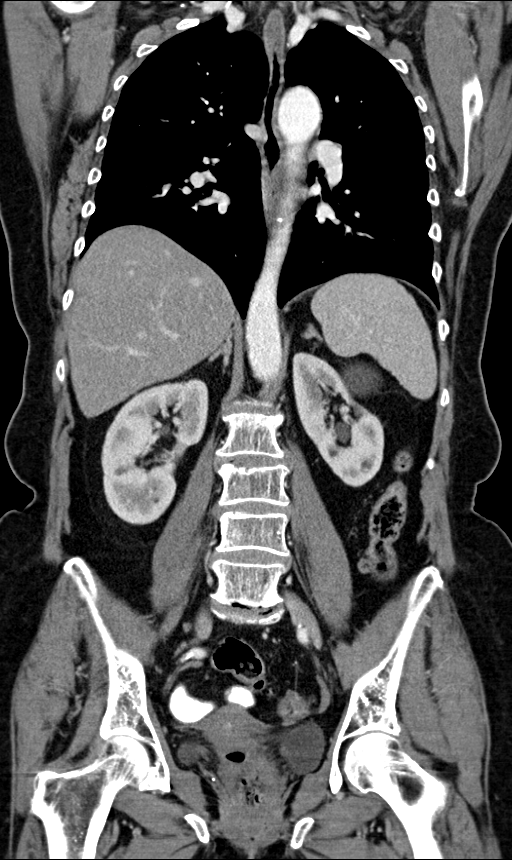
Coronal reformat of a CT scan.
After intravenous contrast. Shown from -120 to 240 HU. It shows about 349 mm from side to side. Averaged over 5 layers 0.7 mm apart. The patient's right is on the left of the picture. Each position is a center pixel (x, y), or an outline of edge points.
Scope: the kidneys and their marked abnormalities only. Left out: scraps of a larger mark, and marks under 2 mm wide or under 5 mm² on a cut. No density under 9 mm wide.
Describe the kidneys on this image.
Right kidney tissue: outline (189, 380) (201, 380) (204, 382) (207, 388) (208, 415) (205, 430) (198, 443) (186, 448) (180, 455) (176, 456) (173, 460) (174, 468) (172, 473) (176, 483) (176, 489) (172, 501) (163, 514) (157, 520) (149, 524) (136, 525) (127, 522) (120, 518) (111, 508) (103, 485) (104, 476) (101, 464) (101, 454) (106, 441) (106, 434) (122, 408) (136, 395) (161, 385) (182, 383). Left kidney tissue: outline (300, 354) (316, 357) (327, 363) (342, 378) (346, 387) (354, 393) (353, 396) (355, 400) (366, 407) (372, 414) (376, 416) (382, 426) (384, 435) (384, 448) (383, 460) (380, 469) (371, 480) (362, 486) (349, 486) (344, 483) (333, 472) (330, 466) (321, 455) (316, 444) (305, 431) (300, 421) (298, 411) (296, 408) (296, 400) (293, 388) (293, 358).
[{"finding": "abnormality", "kidney": "right", "site": "lateral part", "size": "9 by 5 mm", "location": "center (120, 472)"},
{"finding": "abnormality", "kidney": "right", "notes": "smaller than 5 mm in this plane", "location": "center (156, 501)"},
{"finding": "abnormality", "kidney": "left", "site": "medial part", "size": "8 by 6 mm", "location": "center (332, 452)"},
{"finding": "abnormality", "kidney": "left", "site": "lateral part", "size": "28 by 19 mm", "density": "attenuation near 5 HU, darker than the nearby kidney tissue (about 125 HU)", "location": "center (362, 379)"},
{"finding": "abnormality", "kidney": "left", "site": "lateral part", "size": "8 by 6 mm", "location": "center (367, 464)"}]